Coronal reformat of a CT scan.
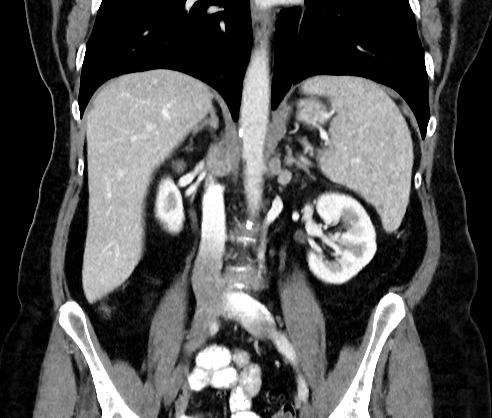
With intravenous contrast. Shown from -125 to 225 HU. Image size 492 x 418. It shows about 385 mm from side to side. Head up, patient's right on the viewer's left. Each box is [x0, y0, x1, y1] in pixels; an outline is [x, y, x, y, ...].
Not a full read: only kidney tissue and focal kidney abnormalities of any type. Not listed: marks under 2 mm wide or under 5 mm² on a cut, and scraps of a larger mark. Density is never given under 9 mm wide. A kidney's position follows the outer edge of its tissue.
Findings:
Right kidney tissue: outline [168, 179, 172, 179, 178, 187, 184, 208, 183, 225, 175, 233, 161, 221, 157, 211, 157, 197, 160, 192, 159, 185, 160, 183, 165, 182]. Left kidney tissue: outline [327, 193, 338, 193, 346, 195, 356, 200, 368, 214, 375, 228, 376, 234, 377, 249, 372, 259, 356, 275, 342, 284, 334, 284, 321, 279, 314, 274, 309, 265, 310, 252, 321, 257, 325, 262, 334, 261, 338, 258, 334, 255, 334, 252, 341, 243, 344, 230, 339, 224, 326, 224, 320, 216, 317, 208, 319, 199].
No focal abnormality is recorded in either kidney on this cut.